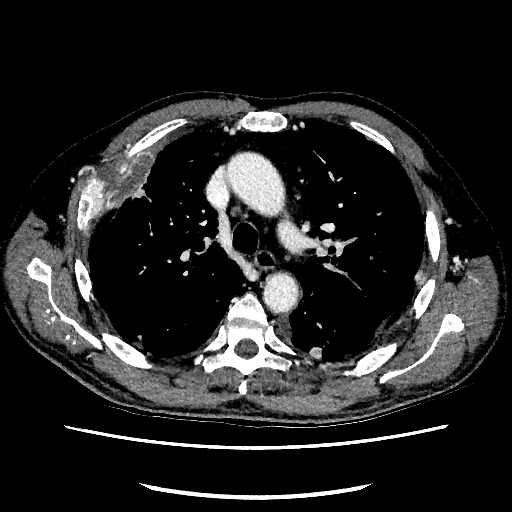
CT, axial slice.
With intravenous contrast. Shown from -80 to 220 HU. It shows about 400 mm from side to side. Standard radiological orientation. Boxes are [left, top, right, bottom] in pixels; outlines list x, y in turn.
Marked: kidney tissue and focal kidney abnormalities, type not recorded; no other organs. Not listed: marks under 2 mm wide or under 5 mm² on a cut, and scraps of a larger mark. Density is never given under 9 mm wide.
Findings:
No kidney is on this slice, which lies about 16 cm above the level of the kidneys.